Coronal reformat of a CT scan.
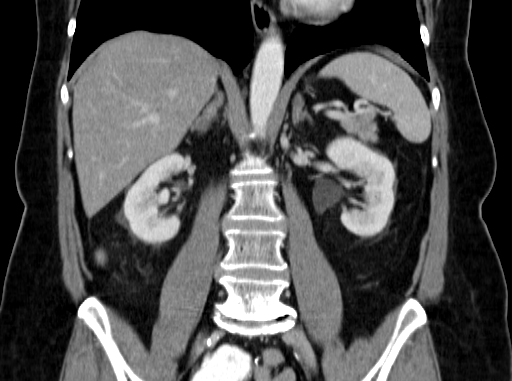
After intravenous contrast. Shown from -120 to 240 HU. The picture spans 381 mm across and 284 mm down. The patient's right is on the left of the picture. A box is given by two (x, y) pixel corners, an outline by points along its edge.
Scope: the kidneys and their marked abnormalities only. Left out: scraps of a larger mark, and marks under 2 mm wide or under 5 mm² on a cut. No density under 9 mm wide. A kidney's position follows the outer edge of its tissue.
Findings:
Right kidney tissue: outline (176, 152) (183, 157) (184, 168) (181, 171) (172, 175) (169, 179) (162, 182) (157, 188) (156, 192) (160, 200) (159, 214) (161, 216) (177, 216) (179, 219) (180, 228) (175, 235) (168, 241) (162, 243) (149, 243) (144, 241) (134, 231) (129, 222) (129, 219) (124, 213) (124, 202) (130, 188) (140, 178) (146, 169) (150, 167) (153, 163) (155, 163) (157, 160). Left kidney tissue: outline (341, 138) (357, 140) (360, 143) (369, 147) (373, 151) (383, 155) (394, 168) (395, 177) (392, 184) (394, 203) (392, 206) (392, 211) (383, 231) (371, 238) (362, 238) (356, 236) (344, 226) (341, 219) (344, 209) (349, 211) (351, 209) (360, 210) (366, 202) (365, 187) (358, 176) (354, 172) (343, 170) (337, 166) (328, 156) (327, 149) (329, 145) (335, 140).
No lesion is recorded in the left kidney on this cut.